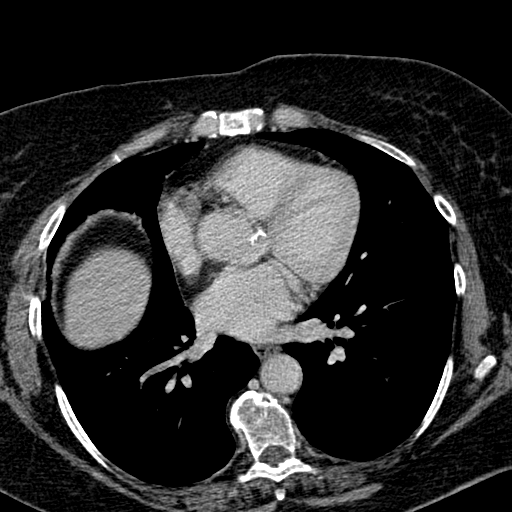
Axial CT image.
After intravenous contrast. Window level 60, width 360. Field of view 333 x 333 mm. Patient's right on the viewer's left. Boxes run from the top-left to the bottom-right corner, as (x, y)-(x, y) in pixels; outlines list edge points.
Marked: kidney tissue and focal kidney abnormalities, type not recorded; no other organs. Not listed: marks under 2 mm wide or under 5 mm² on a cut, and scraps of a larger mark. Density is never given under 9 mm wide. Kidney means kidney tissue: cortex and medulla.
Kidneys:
The slice lies above the level of the kidneys, by about 11 cm; no kidney tissue is cut.